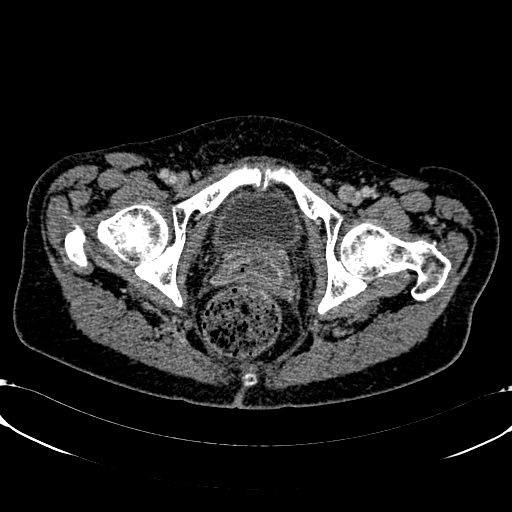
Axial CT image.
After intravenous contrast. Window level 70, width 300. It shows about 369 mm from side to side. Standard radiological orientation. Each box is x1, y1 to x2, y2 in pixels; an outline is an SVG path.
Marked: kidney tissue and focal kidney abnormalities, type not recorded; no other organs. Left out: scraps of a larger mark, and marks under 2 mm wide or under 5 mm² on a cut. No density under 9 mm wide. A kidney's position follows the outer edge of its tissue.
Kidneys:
This slice is roughly 17 cm below the level of the kidneys and shows no kidney.